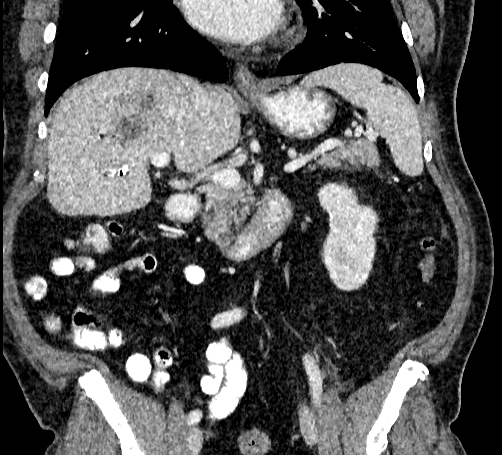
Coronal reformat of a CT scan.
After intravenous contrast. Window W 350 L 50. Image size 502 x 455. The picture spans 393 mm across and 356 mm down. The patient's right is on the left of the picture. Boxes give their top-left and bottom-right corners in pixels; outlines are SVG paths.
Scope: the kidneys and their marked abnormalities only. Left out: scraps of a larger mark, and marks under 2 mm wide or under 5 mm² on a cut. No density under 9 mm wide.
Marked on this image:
The right kidney is not seen on this cut. Left kidney tissue: x1=317 y1=185 x2=376 y2=293.
No abnormality is recorded in the left kidney on this cut.